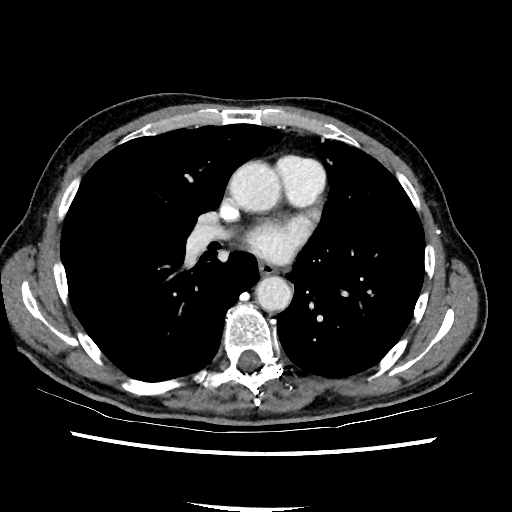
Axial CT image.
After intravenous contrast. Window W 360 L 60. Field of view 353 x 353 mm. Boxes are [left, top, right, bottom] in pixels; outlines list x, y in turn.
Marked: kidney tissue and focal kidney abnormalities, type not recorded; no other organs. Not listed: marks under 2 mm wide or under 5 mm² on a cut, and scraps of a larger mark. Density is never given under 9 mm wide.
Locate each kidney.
No kidney is on this slice, which lies roughly 12 cm above the level of the kidneys.
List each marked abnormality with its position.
None.